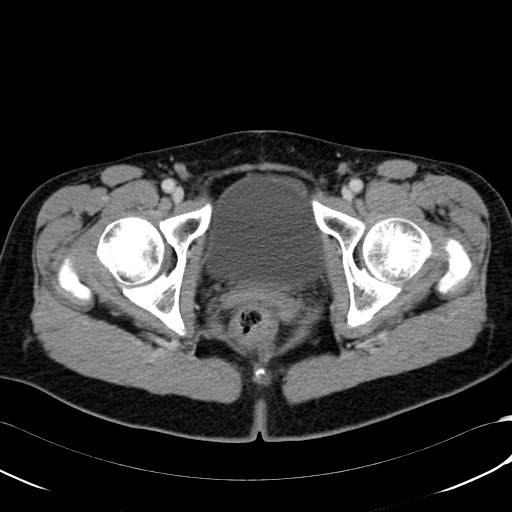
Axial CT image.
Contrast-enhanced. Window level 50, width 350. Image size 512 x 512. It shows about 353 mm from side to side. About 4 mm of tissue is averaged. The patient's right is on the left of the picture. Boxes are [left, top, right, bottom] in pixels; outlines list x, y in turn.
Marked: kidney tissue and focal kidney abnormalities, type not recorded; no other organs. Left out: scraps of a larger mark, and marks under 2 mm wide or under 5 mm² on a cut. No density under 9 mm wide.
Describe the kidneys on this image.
The slice lies below the level of the kidneys, by roughly 17 cm; no kidney tissue is cut.